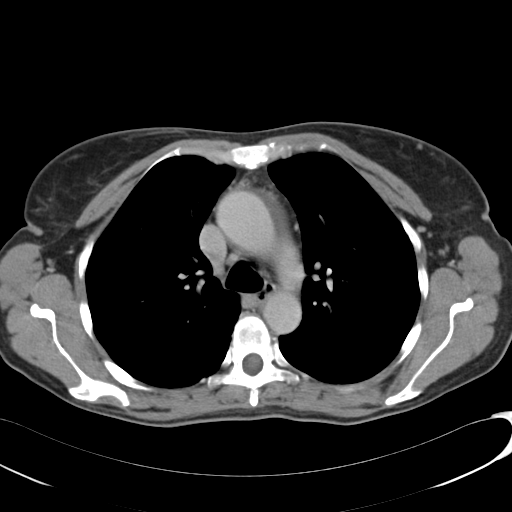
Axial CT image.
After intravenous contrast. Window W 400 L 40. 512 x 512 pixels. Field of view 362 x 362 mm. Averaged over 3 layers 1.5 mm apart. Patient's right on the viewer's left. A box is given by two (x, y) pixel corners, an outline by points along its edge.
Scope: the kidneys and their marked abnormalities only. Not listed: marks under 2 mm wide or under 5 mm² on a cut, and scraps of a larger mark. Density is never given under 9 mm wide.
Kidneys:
No kidney is on this slice, which lies roughly 14 cm above the level of the kidneys.